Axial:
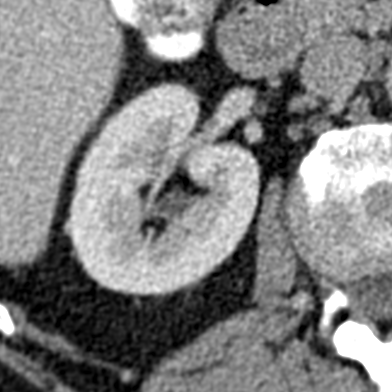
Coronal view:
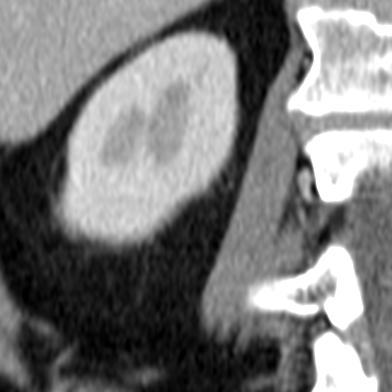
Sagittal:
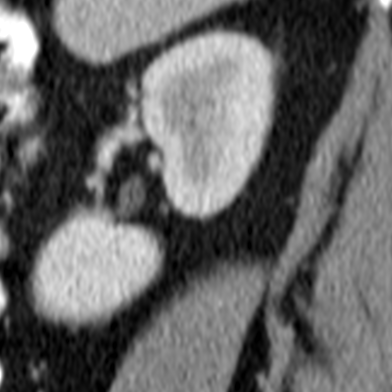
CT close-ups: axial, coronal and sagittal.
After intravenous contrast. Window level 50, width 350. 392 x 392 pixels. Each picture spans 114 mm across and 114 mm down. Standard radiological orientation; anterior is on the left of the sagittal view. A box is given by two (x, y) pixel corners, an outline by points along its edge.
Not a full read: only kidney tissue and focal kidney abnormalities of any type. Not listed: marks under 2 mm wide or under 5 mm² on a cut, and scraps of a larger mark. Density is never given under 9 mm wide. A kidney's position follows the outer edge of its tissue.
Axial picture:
Right kidney tissue: (66, 82)-(263, 296).
The right kidney shows no marked lesion here.
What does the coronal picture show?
The right renal parenchyma is at (57, 24)-(239, 248).
The right kidney shows no marked lesion here.
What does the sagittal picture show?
Right kidney tissue: in two parts, outline (81, 209) (91, 209) (96, 213) (118, 219) (123, 223) (143, 226) (154, 237) (158, 247) (158, 267) (147, 285) (122, 306) (115, 308) (109, 315) (97, 317) (83, 326) (68, 327) (54, 321) (41, 310) (38, 299) (34, 294) (34, 268) (41, 251) (58, 226) (70, 215) and outline (211, 27) (236, 28) (266, 50) (274, 61) (275, 94) (272, 101) (272, 115) (265, 133) (262, 149) (241, 190) (233, 201) (219, 212) (206, 219) (196, 219) (177, 213) (168, 201) (161, 170) (160, 154) (144, 129) (144, 75) (149, 70) (154, 59) (177, 44) (190, 41) (197, 34).
The right kidney shows no marked lesion here.